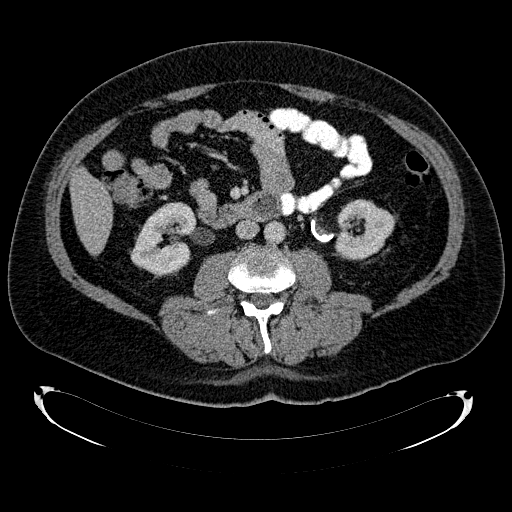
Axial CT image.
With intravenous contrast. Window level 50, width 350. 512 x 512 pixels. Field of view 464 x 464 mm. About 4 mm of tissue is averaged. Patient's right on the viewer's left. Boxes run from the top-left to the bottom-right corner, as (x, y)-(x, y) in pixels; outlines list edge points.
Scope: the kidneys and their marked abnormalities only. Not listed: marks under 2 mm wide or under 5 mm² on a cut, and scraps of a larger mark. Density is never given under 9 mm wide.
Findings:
Right kidney tissue: outline (177, 202) (181, 202) (189, 206) (193, 210) (196, 216) (196, 226) (190, 233) (187, 234) (176, 232) (173, 229) (168, 232) (164, 232) (161, 236) (162, 242) (158, 246) (161, 249) (163, 249) (166, 247) (171, 247) (177, 243) (183, 243) (190, 249) (190, 259) (182, 269) (165, 275) (155, 275) (144, 271) (137, 266) (132, 261) (131, 258) (131, 250) (142, 230) (143, 225) (160, 208) (168, 204) (173, 204). Left kidney tissue: outline (356, 200) (367, 200) (375, 204) (379, 208) (389, 212) (394, 220) (394, 231) (385, 240) (385, 243) (382, 248) (376, 254) (364, 259) (351, 259) (340, 254) (336, 248) (337, 237) (341, 232) (345, 231) (354, 236) (361, 236) (365, 232) (366, 221) (364, 219) (353, 219) (344, 221) (343, 221) (346, 222) (344, 225) (337, 222) (337, 217) (340, 212) (346, 206).
No focal abnormality is marked in either kidney on this image.